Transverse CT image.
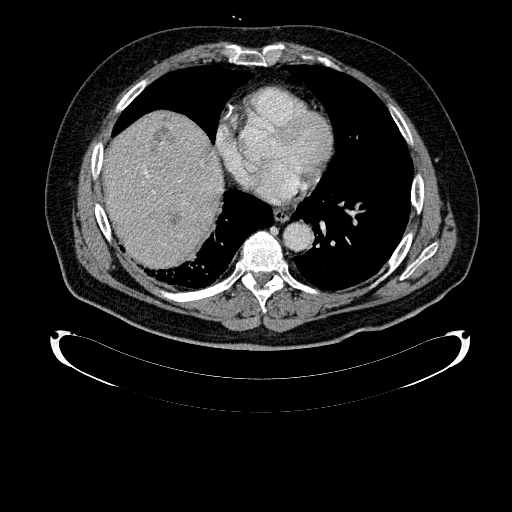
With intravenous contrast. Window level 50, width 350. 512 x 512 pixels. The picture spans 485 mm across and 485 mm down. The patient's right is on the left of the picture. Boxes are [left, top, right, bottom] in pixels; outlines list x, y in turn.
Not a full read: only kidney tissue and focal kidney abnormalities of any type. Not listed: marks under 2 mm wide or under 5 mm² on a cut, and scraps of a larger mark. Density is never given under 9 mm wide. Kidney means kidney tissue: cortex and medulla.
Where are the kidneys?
The slice lies above the level of the kidneys, by roughly 10 cm; no kidney tissue is cut.
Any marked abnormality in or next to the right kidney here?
No.
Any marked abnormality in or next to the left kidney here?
No.